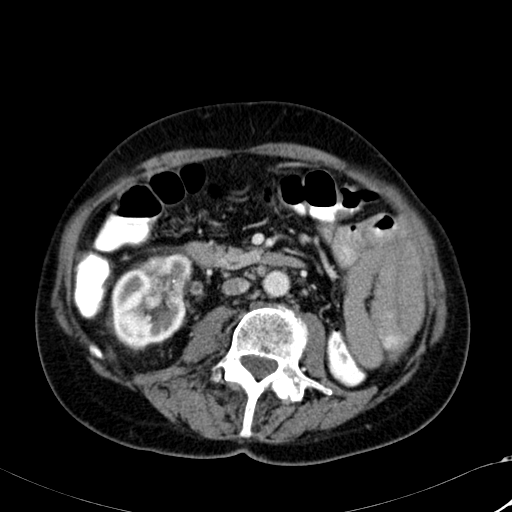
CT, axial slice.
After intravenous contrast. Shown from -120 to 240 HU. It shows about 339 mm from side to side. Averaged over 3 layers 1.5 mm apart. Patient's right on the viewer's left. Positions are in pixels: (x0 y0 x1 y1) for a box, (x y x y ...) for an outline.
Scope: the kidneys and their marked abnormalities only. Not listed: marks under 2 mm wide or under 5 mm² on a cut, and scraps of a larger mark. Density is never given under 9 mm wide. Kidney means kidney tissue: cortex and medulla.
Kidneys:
Right kidney tissue: (110 253 194 349); the slice crosses its lower pole. The left renal fossa holds no kidney.
The right kidney shows no marked focal abnormality here.